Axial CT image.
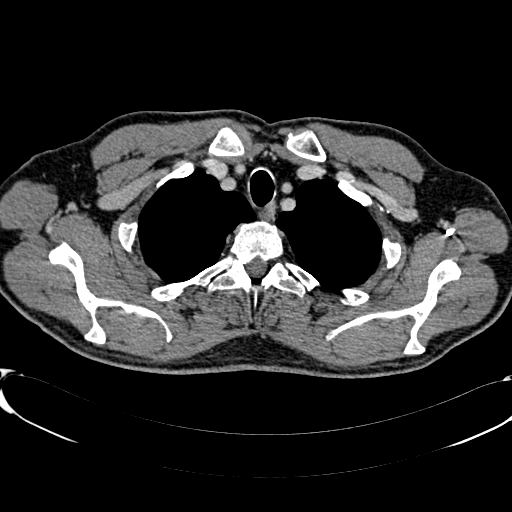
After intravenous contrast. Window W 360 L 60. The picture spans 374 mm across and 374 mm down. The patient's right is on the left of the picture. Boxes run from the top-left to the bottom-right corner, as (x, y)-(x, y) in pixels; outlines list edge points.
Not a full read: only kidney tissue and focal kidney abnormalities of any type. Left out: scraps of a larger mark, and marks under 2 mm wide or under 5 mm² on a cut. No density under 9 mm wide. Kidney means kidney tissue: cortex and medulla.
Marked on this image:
This slice is roughly 24 cm above the level of the kidneys and shows no kidney.